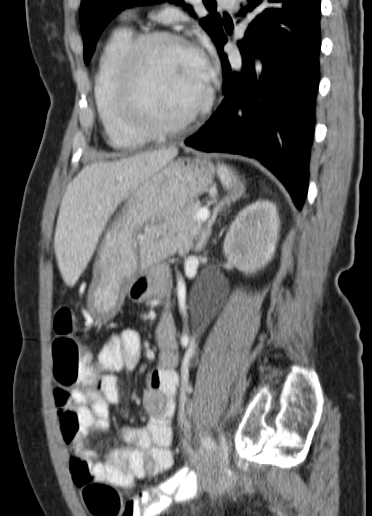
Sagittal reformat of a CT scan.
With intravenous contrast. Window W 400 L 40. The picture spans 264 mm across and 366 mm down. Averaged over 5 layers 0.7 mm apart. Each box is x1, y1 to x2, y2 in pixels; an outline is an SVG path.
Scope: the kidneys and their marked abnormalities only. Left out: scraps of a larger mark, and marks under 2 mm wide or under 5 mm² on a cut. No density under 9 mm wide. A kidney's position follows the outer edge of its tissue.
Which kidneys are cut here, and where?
The left renal parenchyma is at x1=222 y1=197 x2=281 y2=277.
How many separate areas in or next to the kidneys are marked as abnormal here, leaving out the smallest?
None.
No focal abnormality is marked in the left kidney on this image.